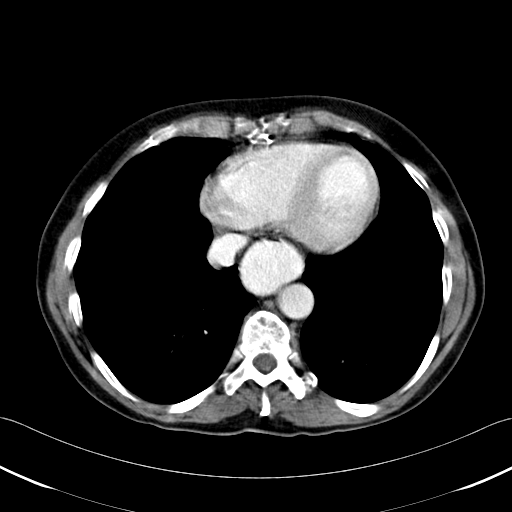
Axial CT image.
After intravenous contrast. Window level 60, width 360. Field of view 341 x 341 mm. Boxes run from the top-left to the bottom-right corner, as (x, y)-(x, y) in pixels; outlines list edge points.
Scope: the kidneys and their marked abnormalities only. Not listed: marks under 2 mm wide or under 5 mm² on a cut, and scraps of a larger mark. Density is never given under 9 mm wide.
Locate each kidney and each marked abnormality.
The slice lies above the level of the kidneys, by roughly 4 cm; no kidney tissue is cut.